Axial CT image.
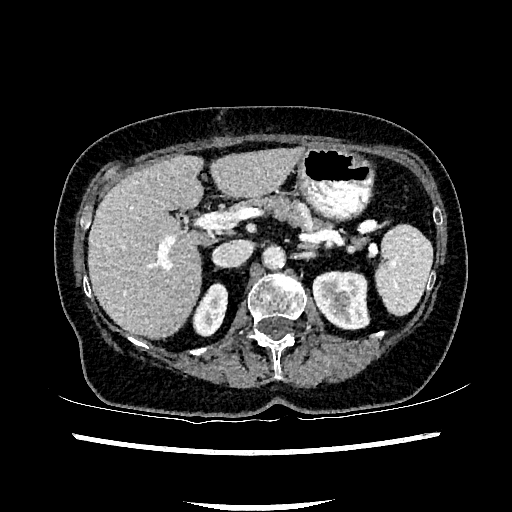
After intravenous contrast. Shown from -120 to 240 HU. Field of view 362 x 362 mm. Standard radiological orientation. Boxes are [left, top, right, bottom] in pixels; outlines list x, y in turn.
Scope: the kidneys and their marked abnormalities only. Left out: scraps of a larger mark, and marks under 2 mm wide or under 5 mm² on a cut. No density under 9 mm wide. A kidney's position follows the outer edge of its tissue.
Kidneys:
Right kidney tissue: outline [214, 285, 223, 285, 228, 292, 228, 307, 226, 308, 226, 314, 225, 312, 223, 315, 224, 318, 215, 333, 210, 335, 200, 335, 195, 331, 194, 326, 196, 310, 207, 290], at the level of its upper third. Left kidney tissue: outline [329, 272, 347, 272, 360, 275, 364, 278, 366, 283, 366, 306, 369, 315, 369, 323, 366, 326, 358, 330, 343, 329, 328, 320, 328, 317, 318, 306, 313, 295, 313, 282, 315, 280, 316, 282, 316, 281, 317, 277, 323, 276], cut through its upper third.
No focal abnormality is recorded in either kidney on this cut.